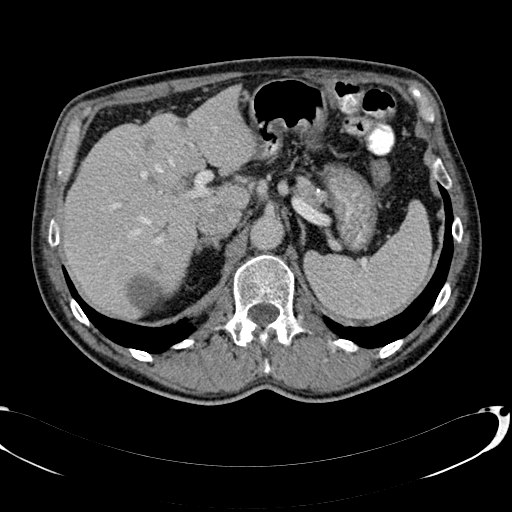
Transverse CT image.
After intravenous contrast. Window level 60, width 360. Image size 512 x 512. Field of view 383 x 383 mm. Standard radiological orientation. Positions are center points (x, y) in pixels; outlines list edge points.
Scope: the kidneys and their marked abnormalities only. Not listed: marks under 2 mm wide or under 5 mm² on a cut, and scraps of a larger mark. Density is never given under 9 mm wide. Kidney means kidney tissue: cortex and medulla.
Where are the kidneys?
On the right, this cut meets only the lesion; it joins the kidney tissue on other slices. The left kidney is not seen on this cut.
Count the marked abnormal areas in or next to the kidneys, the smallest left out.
One.
- 2.6 x 2.6 cm lesion of the right kidney, outline (137, 277) (142, 278) (147, 277) (149, 279) (156, 281) (159, 285) (161, 285) (161, 294) (159, 300) (156, 305) (149, 311) (141, 312) (133, 305) (131, 305) (130, 298) (128, 296) (128, 284) (131, 280); average density 35 HU.